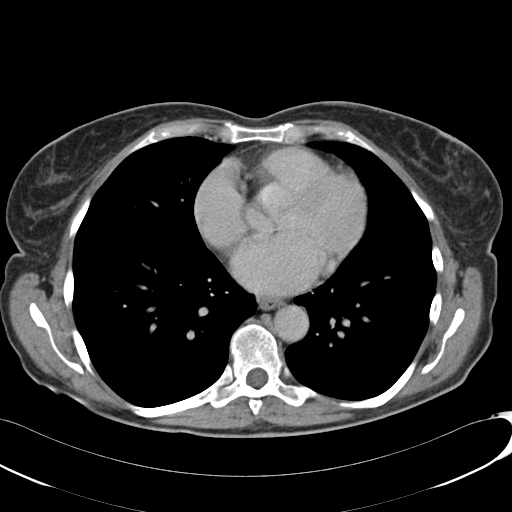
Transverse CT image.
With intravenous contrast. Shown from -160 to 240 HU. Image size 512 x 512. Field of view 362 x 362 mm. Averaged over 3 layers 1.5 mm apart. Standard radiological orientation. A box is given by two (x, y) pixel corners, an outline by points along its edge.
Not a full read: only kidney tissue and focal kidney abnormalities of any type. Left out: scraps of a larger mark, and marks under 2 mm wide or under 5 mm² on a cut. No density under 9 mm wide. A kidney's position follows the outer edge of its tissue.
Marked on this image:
The slice lies above the level of the kidneys, by about 7 cm; no kidney tissue is cut.